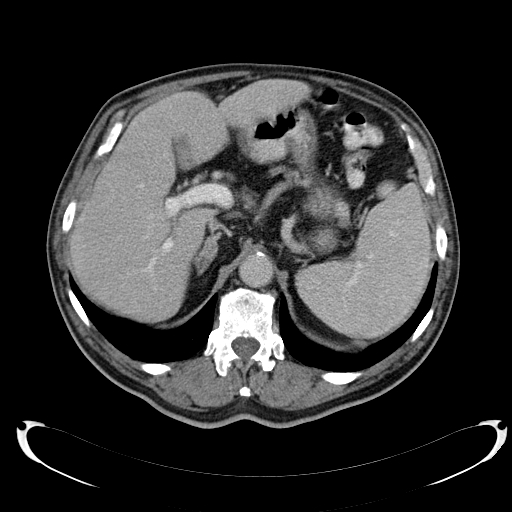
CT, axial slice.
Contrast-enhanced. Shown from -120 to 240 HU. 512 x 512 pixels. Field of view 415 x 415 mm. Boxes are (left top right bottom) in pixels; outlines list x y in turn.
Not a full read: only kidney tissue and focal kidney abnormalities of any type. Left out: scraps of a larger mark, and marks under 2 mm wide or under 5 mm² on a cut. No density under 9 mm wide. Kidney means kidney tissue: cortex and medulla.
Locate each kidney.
This slice is about 3 cm above the level of the kidneys and shows no kidney.
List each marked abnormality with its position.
None.